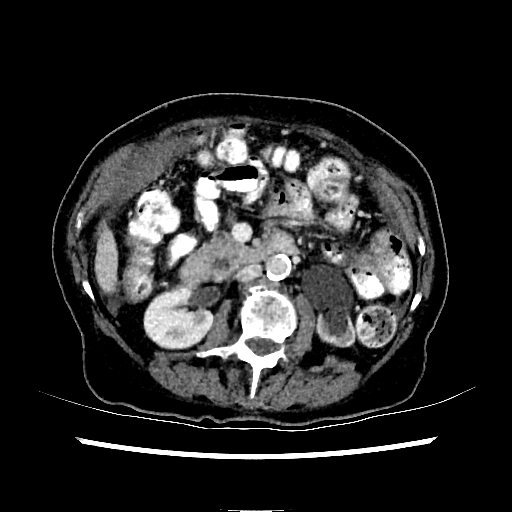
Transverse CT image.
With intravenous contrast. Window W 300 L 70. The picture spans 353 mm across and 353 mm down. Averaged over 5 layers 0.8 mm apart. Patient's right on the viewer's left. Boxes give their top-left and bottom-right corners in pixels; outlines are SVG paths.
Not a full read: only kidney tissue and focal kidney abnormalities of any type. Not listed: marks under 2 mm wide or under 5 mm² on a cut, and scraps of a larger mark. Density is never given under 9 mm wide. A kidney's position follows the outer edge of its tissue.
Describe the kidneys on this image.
The right renal parenchyma is at x1=143 y1=283 x2=215 y2=351, cut through its interpolar region. Left kidney x1=316 y1=312 x2=357 y2=348; the slice crosses its lower pole.
No focal abnormality is marked in either kidney on this image.